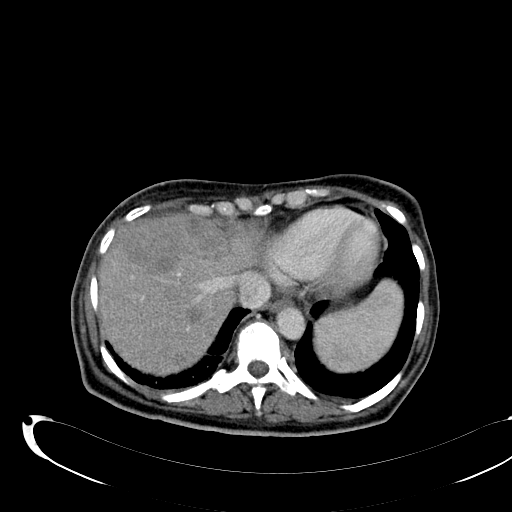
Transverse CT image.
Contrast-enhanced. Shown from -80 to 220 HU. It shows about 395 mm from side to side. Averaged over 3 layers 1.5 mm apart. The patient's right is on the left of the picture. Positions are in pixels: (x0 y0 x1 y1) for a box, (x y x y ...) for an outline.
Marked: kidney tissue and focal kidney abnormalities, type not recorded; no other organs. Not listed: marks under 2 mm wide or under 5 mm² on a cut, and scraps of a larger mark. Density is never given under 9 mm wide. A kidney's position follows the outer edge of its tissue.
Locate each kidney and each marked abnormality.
No kidney is on this slice, which lies about 3 cm above the level of the kidneys.